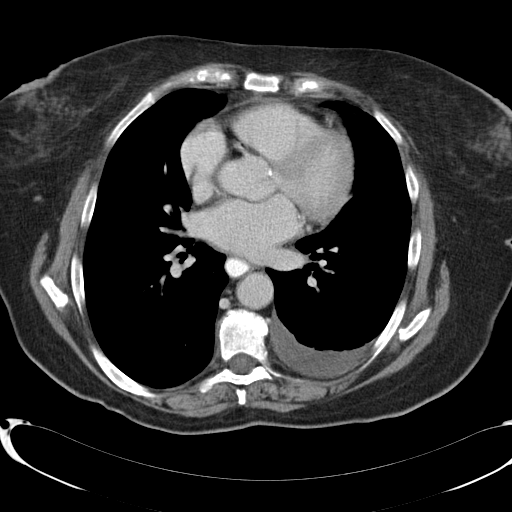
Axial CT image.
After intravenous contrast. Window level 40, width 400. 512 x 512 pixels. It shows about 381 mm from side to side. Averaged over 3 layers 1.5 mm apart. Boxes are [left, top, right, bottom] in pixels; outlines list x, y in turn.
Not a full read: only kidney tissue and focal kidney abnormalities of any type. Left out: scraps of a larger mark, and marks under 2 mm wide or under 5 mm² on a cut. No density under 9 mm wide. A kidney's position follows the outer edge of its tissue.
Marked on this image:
The slice lies above the level of the kidneys, by roughly 10 cm; no kidney tissue is cut.